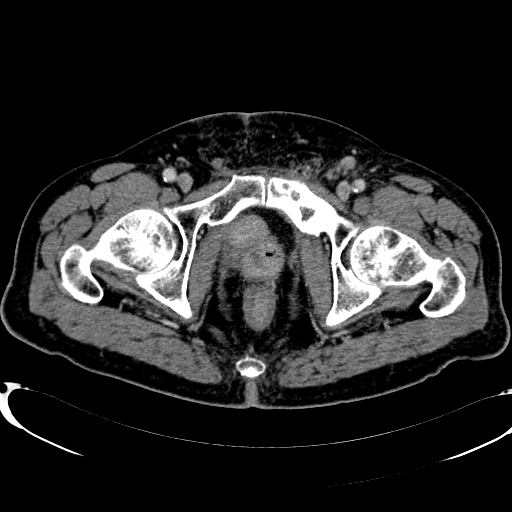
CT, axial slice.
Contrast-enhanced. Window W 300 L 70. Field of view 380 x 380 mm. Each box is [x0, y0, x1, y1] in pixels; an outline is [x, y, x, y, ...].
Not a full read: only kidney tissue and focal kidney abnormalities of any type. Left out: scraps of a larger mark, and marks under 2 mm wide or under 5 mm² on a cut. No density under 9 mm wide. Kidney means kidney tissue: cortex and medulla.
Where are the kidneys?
This slice is roughly 15 cm below the level of the kidney and shows no kidney.
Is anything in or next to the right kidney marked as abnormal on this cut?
No.
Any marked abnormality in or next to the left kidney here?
No.